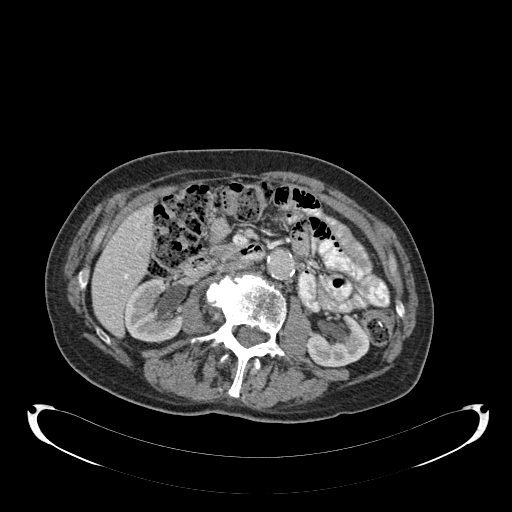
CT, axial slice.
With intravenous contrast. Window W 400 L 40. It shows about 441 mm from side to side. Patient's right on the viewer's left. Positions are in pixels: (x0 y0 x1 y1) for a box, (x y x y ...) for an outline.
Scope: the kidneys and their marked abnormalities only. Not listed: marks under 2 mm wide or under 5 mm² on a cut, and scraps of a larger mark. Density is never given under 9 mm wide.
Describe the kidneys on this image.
Right kidney tissue: (123 277 184 344); the slice crosses its interpolar region. The left renal parenchyma is at (306 314 371 369).
No focal abnormality is marked in either kidney on this image.